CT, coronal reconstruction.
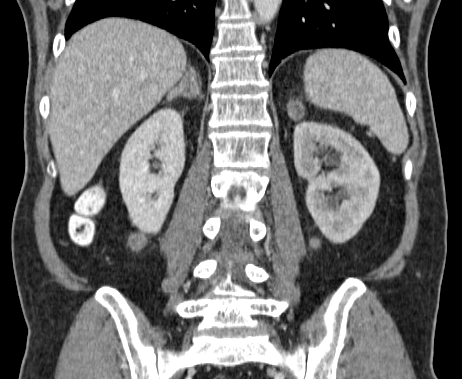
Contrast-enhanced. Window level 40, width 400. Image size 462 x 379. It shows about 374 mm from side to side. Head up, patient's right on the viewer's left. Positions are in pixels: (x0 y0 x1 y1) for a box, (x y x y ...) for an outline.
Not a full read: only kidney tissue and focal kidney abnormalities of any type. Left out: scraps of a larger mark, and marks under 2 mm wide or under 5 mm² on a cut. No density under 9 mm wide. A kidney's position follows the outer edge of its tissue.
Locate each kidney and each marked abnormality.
Right kidney (117 105 187 235). The left renal parenchyma is at (292 120 382 246).
No focal abnormality is marked in either kidney on this image.